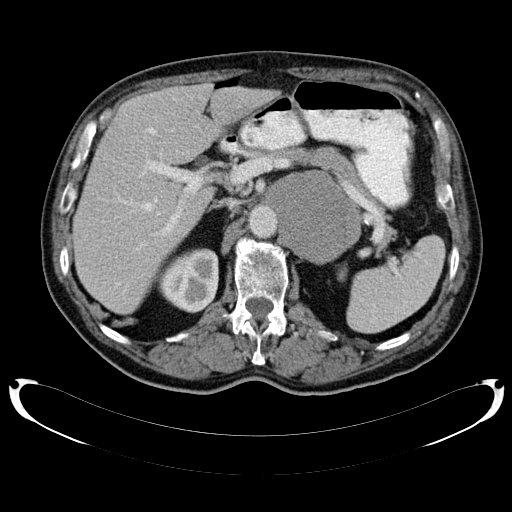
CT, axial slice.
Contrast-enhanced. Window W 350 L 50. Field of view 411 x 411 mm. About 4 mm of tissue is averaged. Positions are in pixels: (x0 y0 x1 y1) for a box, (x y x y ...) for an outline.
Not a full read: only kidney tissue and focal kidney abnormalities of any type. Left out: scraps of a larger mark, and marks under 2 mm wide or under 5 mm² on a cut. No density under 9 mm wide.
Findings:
Right kidney tissue: (158 248 221 314). The left renal parenchyma is at (336 269 347 283).
No focal abnormality is marked in the left kidney on this image.